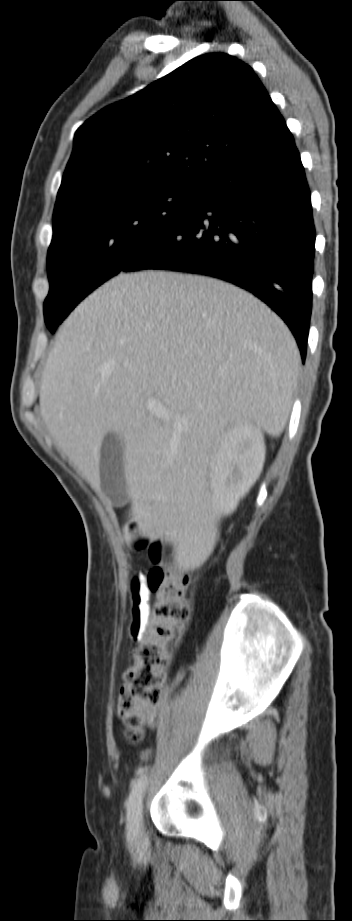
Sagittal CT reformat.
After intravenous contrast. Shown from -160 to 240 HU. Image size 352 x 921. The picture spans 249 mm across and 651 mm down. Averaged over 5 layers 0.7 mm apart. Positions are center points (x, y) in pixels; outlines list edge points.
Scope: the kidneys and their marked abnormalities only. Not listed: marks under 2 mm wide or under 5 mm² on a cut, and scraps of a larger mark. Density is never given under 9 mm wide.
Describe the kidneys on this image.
Right kidney tissue: outline (242, 422) (256, 425) (259, 428) (263, 439) (266, 462) (257, 480) (247, 494) (239, 501) (235, 510) (225, 515) (220, 513) (216, 508) (212, 487) (209, 482) (207, 473) (214, 462) (215, 449) (225, 433).
No focal lesion is recorded in the right kidney on this cut.